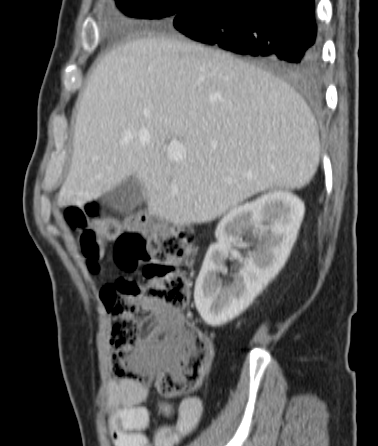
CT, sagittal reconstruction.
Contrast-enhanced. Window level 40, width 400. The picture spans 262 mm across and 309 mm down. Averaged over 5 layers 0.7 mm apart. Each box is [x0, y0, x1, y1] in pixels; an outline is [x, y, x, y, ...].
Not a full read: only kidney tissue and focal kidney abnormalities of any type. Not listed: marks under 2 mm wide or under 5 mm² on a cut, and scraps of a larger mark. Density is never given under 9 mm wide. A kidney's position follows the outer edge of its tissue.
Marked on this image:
The right renal parenchyma is at [193, 189, 307, 328].
No abnormality is recorded in the right kidney on this cut.